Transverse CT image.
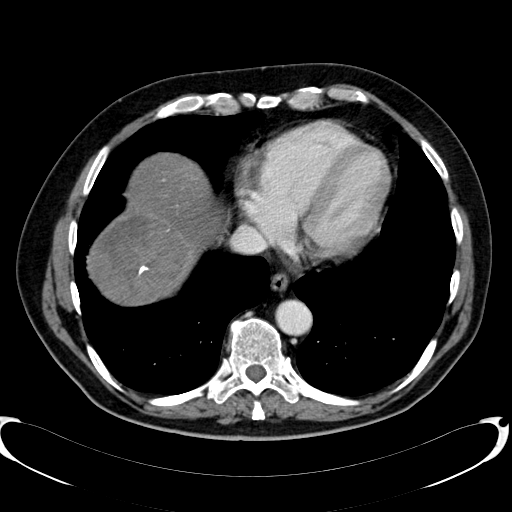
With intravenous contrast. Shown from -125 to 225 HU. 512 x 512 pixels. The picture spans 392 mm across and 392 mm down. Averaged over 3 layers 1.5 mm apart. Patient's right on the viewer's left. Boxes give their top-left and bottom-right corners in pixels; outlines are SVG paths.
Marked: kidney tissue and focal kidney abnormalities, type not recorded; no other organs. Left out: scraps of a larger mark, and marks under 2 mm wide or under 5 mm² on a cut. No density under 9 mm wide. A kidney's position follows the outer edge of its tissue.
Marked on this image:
The slice lies above the level of the kidneys, by roughly 7 cm; no kidney tissue is cut.